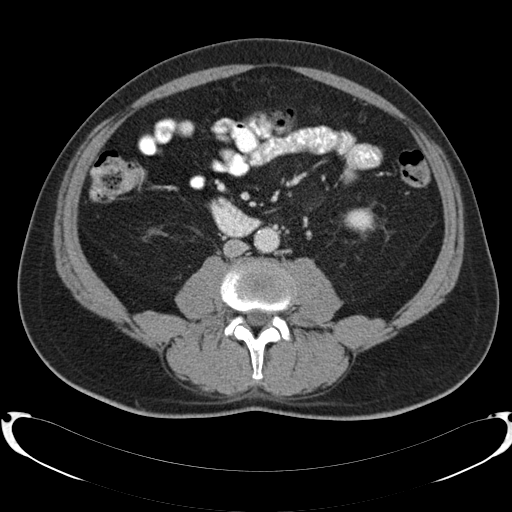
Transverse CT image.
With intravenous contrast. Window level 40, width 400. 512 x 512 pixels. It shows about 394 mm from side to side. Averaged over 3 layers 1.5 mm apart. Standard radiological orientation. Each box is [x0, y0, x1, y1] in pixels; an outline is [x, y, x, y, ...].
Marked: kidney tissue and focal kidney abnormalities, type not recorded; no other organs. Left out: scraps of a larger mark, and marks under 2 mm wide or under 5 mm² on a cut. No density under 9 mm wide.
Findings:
No right kidney on this image. The left renal parenchyma is at [347, 209, 373, 230], at the level of its lower pole.
The left kidney shows no marked lesion here.